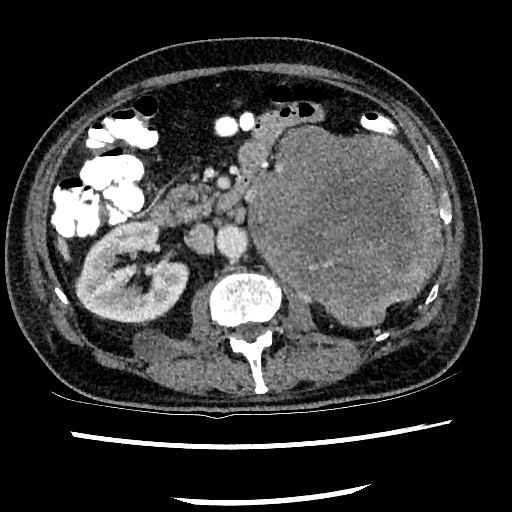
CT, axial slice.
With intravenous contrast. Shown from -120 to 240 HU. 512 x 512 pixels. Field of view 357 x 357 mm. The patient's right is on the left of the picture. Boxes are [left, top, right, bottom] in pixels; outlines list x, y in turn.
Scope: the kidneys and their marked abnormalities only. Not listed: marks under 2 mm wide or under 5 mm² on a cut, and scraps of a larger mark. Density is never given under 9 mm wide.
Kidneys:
Right kidney [75, 220, 191, 325], at the level of its interpolar region. No left kidney tissue is outlined on this cut, only the abnormality.
Abnormality of the left kidney, 148 x 127 mm, outline [305, 126, 317, 126, 330, 134, 337, 134, 341, 136, 385, 136, 396, 140, 410, 153, 417, 162, 420, 171, 428, 184, 437, 204, 440, 214, 441, 231, 444, 243, 444, 254, 442, 254, 442, 260, 439, 262, 435, 273, 421, 292, 421, 295, 415, 296, 418, 297, 418, 300, 413, 302, 394, 304, 388, 309, 383, 320, 374, 326, 365, 328, 347, 327, 343, 325, 324, 306, 317, 304, 308, 297, 301, 295, 295, 291, 288, 284, 282, 281, 268, 265, 252, 233, 248, 214, 248, 199, 252, 190, 253, 182, 262, 172, 268, 172, 276, 165, 278, 150, 287, 135, 295, 129]; average density 50 HU.